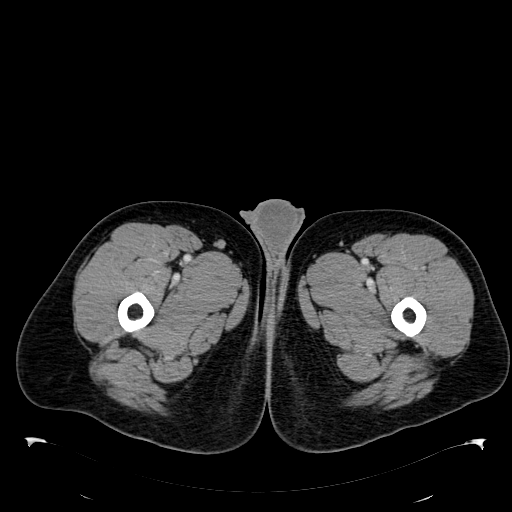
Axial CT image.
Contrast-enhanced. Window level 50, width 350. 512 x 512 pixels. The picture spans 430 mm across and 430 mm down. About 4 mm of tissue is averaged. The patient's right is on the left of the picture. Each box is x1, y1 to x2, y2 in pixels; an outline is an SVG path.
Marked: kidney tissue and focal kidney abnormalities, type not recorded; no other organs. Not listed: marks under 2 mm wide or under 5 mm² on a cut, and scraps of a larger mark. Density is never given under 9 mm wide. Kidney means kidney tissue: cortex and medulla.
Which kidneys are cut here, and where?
No kidney is on this slice, which lies about 32 cm below the level of the kidneys.
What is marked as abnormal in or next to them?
None.